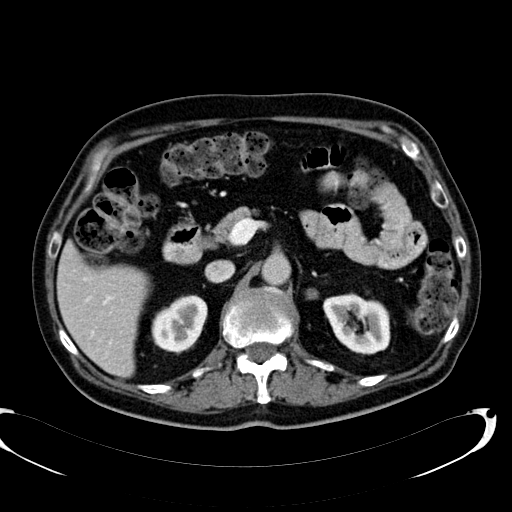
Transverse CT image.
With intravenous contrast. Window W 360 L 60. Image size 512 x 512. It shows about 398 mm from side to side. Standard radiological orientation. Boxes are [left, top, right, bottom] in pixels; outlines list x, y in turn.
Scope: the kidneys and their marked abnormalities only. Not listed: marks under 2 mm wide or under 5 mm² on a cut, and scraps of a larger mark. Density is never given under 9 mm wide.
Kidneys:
Right kidney [151, 294, 209, 354]; the slice crosses its upper pole. The left renal parenchyma is at [321, 292, 392, 356], cut through its upper pole.
No focal abnormality is marked in either kidney on this image.